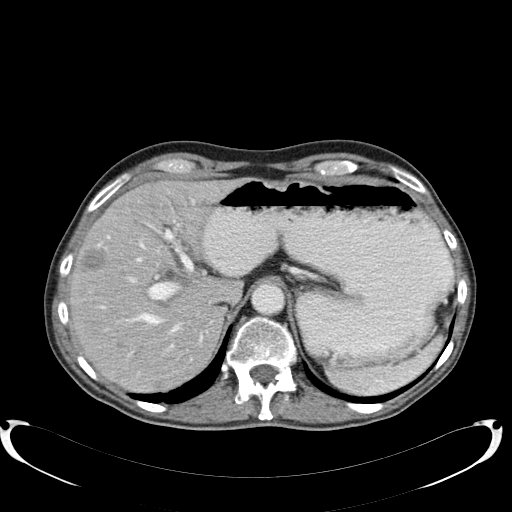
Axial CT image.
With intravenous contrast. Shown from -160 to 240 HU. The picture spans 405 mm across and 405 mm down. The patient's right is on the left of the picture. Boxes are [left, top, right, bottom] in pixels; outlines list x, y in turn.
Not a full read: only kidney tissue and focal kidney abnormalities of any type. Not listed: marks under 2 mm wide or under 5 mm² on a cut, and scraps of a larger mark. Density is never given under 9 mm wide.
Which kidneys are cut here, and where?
This slice is roughly 3 cm above the level of the kidney and shows no kidney.
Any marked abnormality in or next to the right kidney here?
No.
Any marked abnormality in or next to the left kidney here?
No.